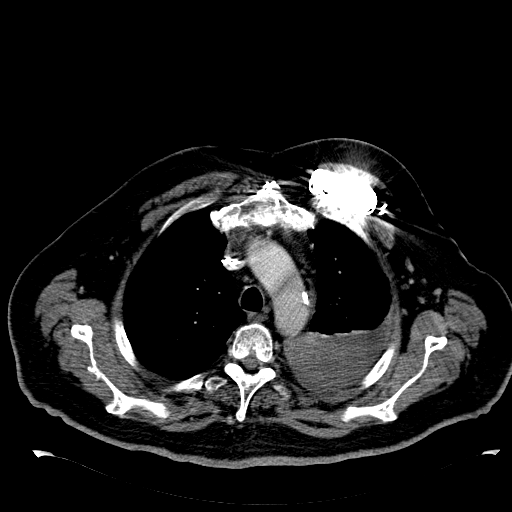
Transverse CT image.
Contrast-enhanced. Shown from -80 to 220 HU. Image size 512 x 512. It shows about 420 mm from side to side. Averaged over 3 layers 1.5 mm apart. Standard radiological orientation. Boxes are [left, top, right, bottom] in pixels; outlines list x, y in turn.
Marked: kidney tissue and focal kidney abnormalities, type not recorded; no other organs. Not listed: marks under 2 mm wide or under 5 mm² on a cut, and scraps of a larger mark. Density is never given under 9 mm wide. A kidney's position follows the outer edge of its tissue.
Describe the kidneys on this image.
This slice is roughly 21 cm above the level of the kidneys and shows no kidney.